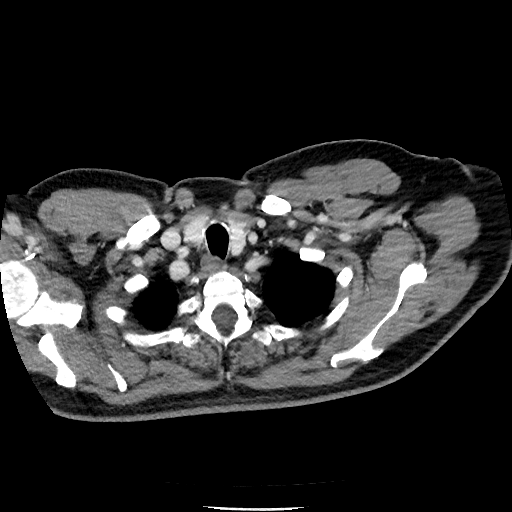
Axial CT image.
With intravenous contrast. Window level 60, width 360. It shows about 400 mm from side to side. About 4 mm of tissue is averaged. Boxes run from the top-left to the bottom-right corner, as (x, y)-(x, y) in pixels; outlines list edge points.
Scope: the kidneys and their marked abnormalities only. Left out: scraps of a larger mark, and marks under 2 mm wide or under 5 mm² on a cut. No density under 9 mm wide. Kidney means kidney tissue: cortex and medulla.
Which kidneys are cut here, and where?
No kidney is on this slice, which lies about 23 cm above the level of the kidney.
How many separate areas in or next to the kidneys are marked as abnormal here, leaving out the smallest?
None.